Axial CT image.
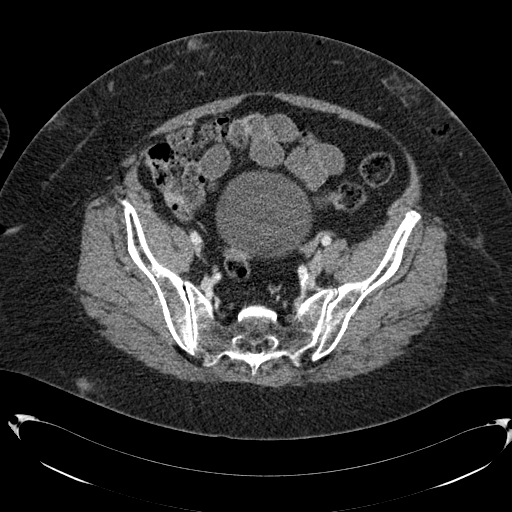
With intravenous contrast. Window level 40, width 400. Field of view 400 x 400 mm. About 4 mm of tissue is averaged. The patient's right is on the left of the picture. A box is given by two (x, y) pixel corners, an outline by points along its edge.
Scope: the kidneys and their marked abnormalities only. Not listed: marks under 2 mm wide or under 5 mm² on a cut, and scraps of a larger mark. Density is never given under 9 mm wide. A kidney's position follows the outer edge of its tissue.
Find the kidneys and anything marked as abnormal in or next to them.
This slice is about 7 cm below the level of the kidneys and shows no kidney.